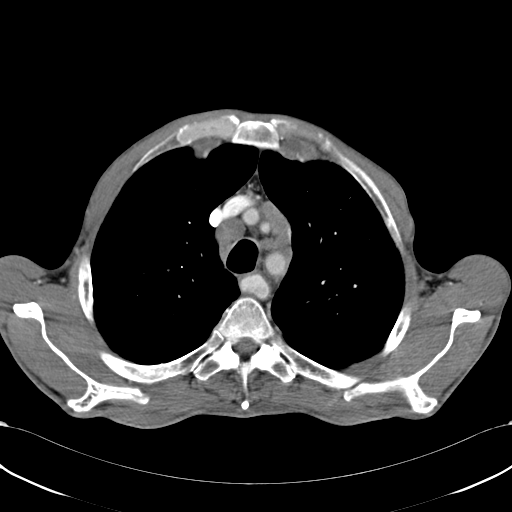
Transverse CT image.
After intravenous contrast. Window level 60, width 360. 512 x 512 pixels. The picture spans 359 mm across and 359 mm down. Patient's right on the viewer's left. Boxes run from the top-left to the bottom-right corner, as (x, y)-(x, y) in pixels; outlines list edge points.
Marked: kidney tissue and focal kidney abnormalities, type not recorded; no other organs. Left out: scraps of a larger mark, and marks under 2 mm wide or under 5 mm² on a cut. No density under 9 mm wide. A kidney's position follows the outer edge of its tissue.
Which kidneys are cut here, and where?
This slice is about 25 cm above the level of the kidney and shows no kidney.
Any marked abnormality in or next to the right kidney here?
No.
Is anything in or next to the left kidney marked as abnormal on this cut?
No.